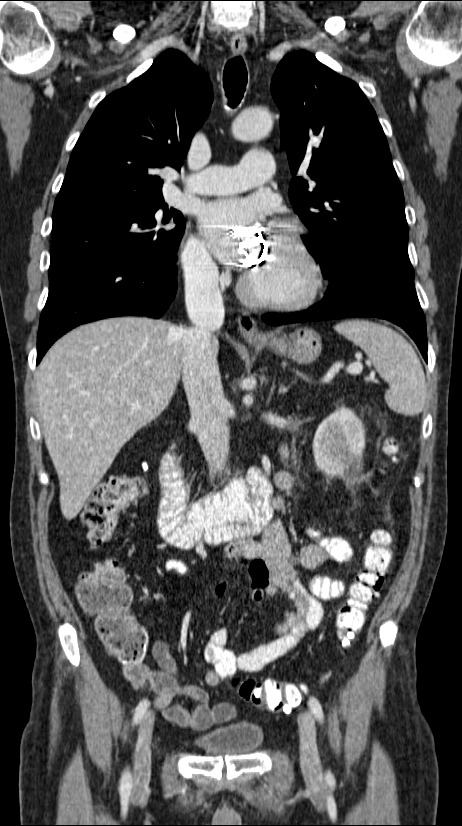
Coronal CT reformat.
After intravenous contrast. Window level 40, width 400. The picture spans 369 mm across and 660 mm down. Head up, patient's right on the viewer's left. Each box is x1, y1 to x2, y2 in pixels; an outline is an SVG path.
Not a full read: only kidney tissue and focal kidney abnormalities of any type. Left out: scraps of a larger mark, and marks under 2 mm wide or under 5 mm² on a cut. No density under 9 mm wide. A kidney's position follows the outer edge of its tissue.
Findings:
No right kidney on this image. Left kidney tissue: outline M342 407L353 411L358 415L365 430L364 458L355 456L353 454L350 456H342L338 459L341 462L340 464L344 466L342 471L344 475H323L315 464L314 436L316 430L318 429L324 419L328 415Z.
| Finding | Site and notes | Size | Density | Location |
|---|---|---|---|---|
| focal lesion, left kidney | lateral part | 33 x 22 mm | - | outline M351 454H354L356 456H360L364 459V466L362 472L366 473V475H364L363 477H359L350 483H347L341 479H329L326 477V475H342L344 473L341 471L345 467L339 465L341 463L338 460L341 456H349Z |